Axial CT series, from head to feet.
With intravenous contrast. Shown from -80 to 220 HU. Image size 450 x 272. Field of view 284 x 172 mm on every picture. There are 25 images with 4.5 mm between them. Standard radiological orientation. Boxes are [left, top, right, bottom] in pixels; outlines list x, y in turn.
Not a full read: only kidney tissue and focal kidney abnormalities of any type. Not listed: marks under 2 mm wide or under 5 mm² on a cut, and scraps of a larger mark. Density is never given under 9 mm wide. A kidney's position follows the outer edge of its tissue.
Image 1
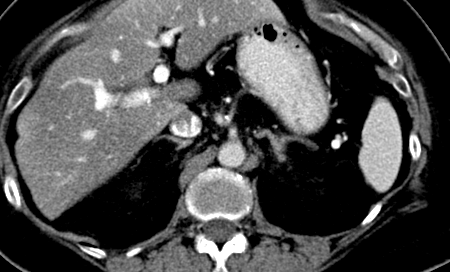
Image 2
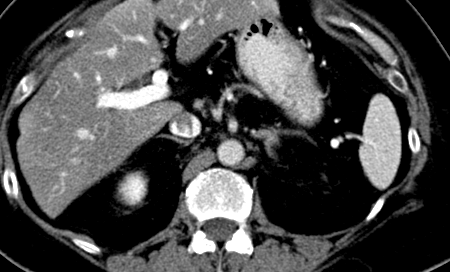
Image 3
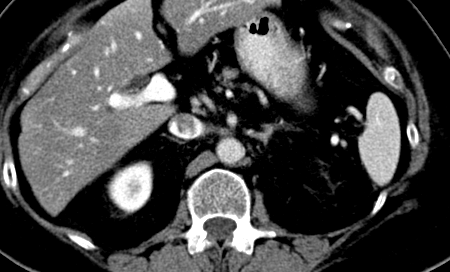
Right kidney: first seen on image 2. No focal abnormality is marked on images 1 to 3.
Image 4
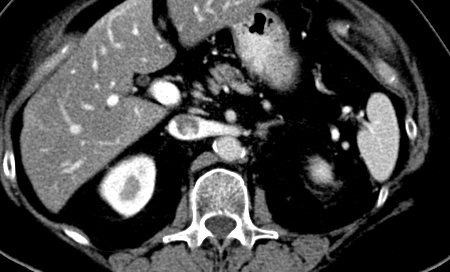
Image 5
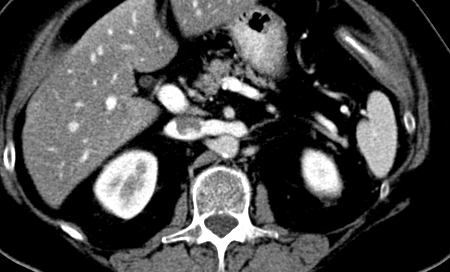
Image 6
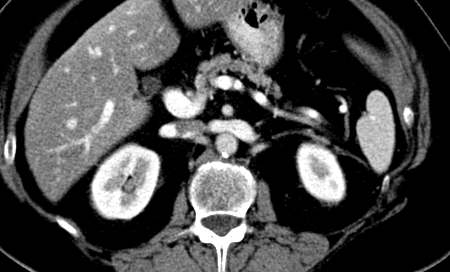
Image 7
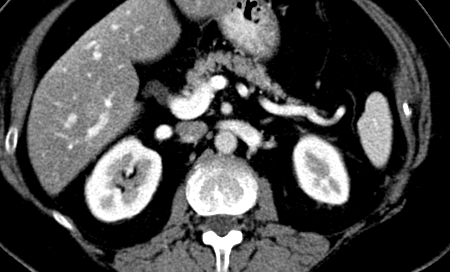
Left kidney: first seen on image 4. Image 6: right kidney [90, 143, 162, 221] and left kidney [297, 142, 347, 202]. Images 4 to 7: no focal abnormality recorded.
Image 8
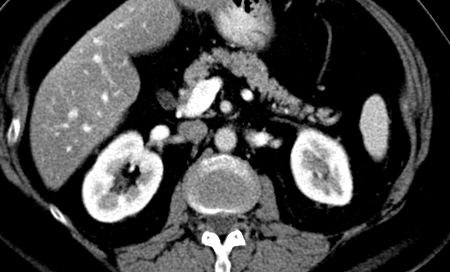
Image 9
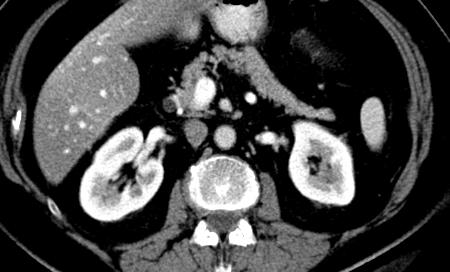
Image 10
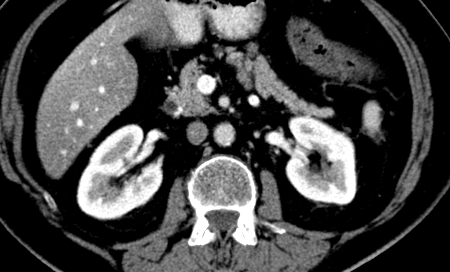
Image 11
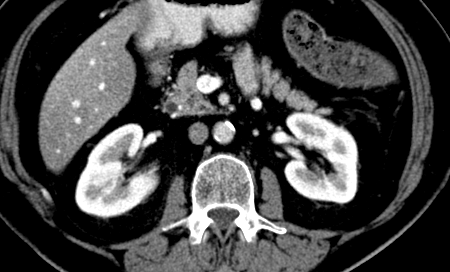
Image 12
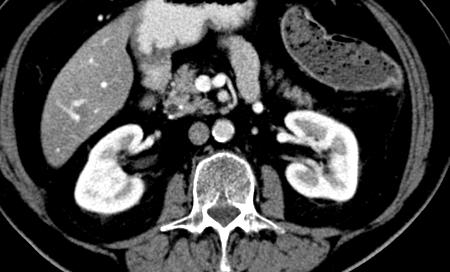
On image 8, right kidney [82, 131, 165, 225] and left kidney [290, 128, 353, 207]. No focal abnormality is marked on images 8 to 12.
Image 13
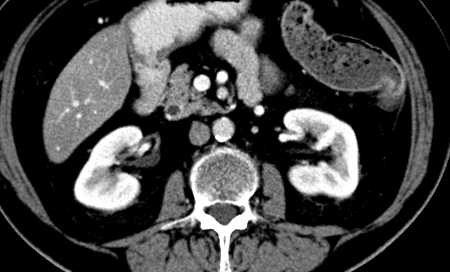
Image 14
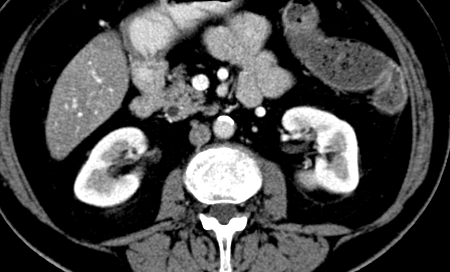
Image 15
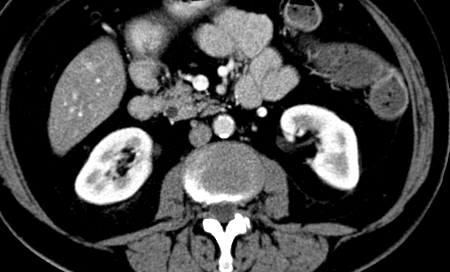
On image 14, right kidney [72, 126, 149, 208] and left kidney [281, 105, 361, 194]. Images 13 to 15: no focal abnormality recorded.
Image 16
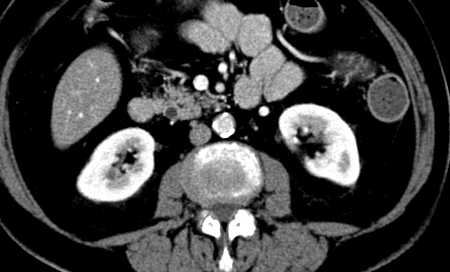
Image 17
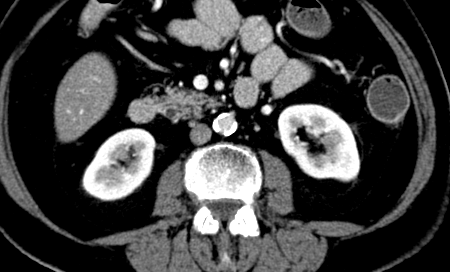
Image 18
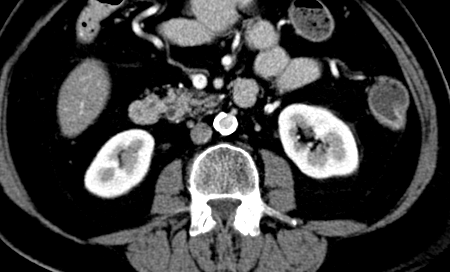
Image 16: right kidney [75, 126, 157, 202] and left kidney [277, 102, 362, 187]. Images 16 to 18: no focal abnormality recorded.
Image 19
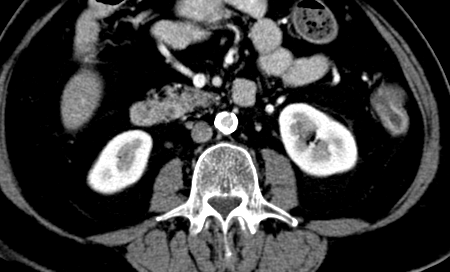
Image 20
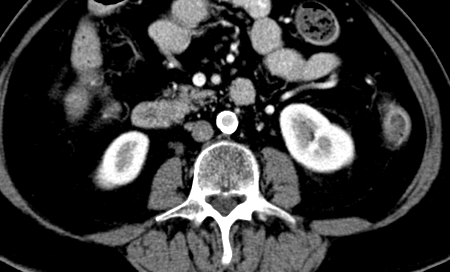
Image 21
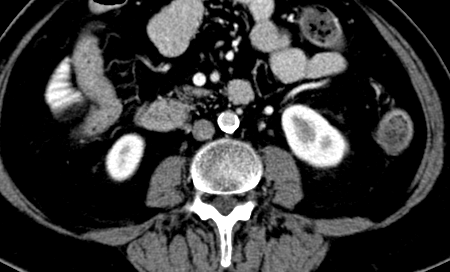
On image 21, right kidney [106, 132, 145, 181] and left kidney [281, 103, 348, 167]. No focal abnormality is marked on images 19 to 21.
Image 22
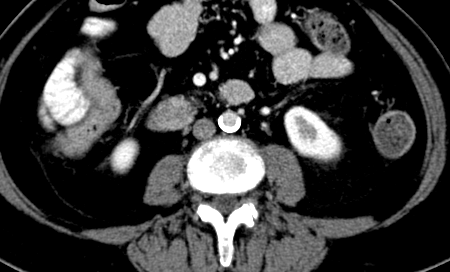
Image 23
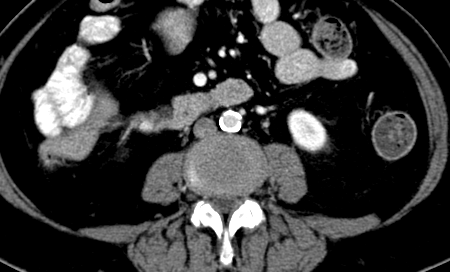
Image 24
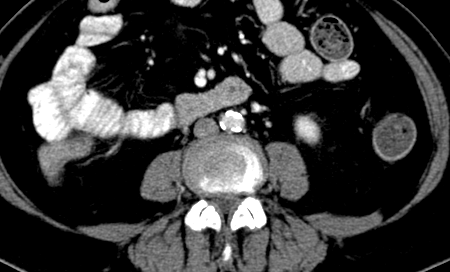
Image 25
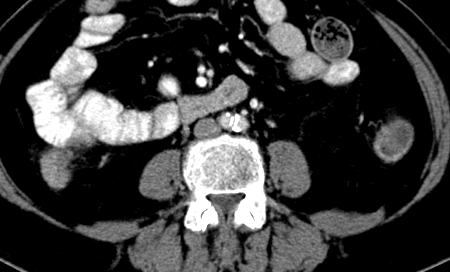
Image 22: right kidney [112, 139, 139, 172] and left kidney [284, 104, 341, 161]. No focal abnormality is marked on images 22 to 25. The right kidney ends on image 22. Left kidney: last seen on image 24.
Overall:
The right kidney measures about 10 cm from pole to pole (tissue volume about 110 mL), with no marked focal abnormalities.
Left kidney: about 10 cm long, about 110 mL of kidney tissue, no marked focal abnormalities.